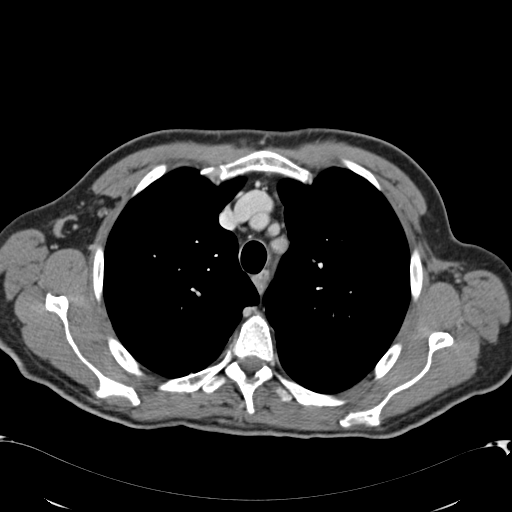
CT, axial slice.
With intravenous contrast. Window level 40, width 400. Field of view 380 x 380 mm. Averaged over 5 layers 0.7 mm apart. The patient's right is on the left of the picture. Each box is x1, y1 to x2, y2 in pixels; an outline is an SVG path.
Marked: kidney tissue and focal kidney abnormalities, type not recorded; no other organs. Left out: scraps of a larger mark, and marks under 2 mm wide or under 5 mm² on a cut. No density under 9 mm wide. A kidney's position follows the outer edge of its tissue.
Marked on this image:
No kidney is on this slice, which lies about 19 cm above the level of the kidneys.